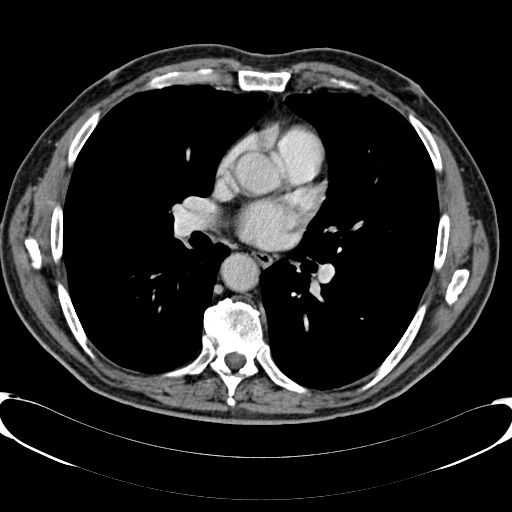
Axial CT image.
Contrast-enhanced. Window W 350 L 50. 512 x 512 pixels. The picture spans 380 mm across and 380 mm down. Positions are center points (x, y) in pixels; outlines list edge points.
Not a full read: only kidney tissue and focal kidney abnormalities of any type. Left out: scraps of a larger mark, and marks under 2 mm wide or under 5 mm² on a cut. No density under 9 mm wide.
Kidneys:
No kidney is on this slice, which lies about 13 cm above the level of the kidneys.